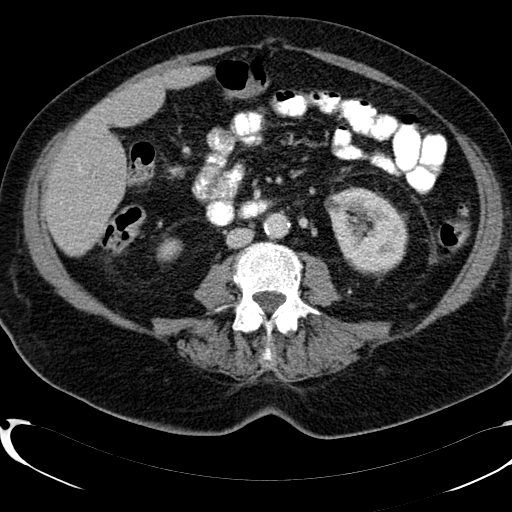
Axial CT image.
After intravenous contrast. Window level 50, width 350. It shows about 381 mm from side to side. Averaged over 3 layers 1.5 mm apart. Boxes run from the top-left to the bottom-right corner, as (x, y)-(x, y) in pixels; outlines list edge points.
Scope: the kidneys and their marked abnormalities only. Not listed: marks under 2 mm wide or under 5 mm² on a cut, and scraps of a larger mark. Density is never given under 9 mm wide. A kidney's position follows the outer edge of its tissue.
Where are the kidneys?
Right kidney tissue: outline (173, 237) (180, 239) (181, 242) (183, 243) (183, 249) (181, 250) (180, 254) (176, 258) (174, 258) (172, 261) (161, 261) (159, 258) (159, 247) (161, 243) (164, 241) (164, 239), at the level of its lower pole. Left kidney tissue: outline (351, 188) (367, 189) (368, 191) (374, 192) (381, 198) (386, 199) (395, 208) (400, 217) (406, 223) (407, 231) (409, 232) (409, 242) (407, 243) (406, 254) (404, 255) (399, 265) (393, 267) (386, 273) (361, 273) (360, 271) (356, 270) (345, 259) (343, 252) (340, 249) (339, 243) (337, 242) (335, 232) (333, 231) (332, 227) (331, 216) (329, 215) (329, 212) (339, 212) (340, 205) (331, 196).
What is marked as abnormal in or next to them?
15 mm lesion of the left kidney, anteromedial part, at (323, 196)-(341, 214); average density 25 HU, hypodense to the adjacent parenchyma (115 HU).
No lesion is recorded in the right kidney on this cut.